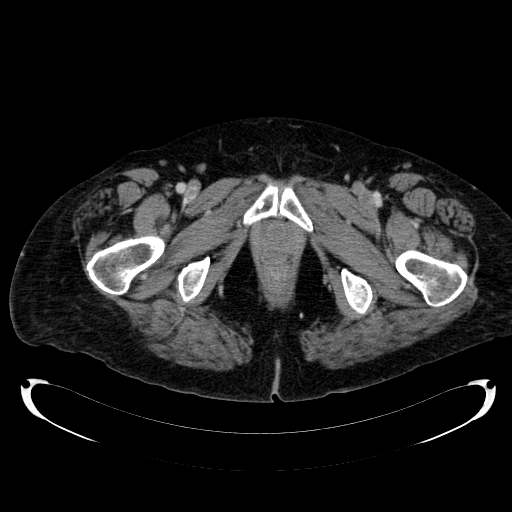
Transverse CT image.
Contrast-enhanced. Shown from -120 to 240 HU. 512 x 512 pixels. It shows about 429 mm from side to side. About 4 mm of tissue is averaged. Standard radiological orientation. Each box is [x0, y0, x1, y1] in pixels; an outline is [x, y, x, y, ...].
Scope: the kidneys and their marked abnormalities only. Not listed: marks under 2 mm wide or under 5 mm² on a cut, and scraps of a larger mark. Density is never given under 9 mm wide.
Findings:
The slice lies below the level of the kidney, by roughly 20 cm; no kidney tissue is cut.